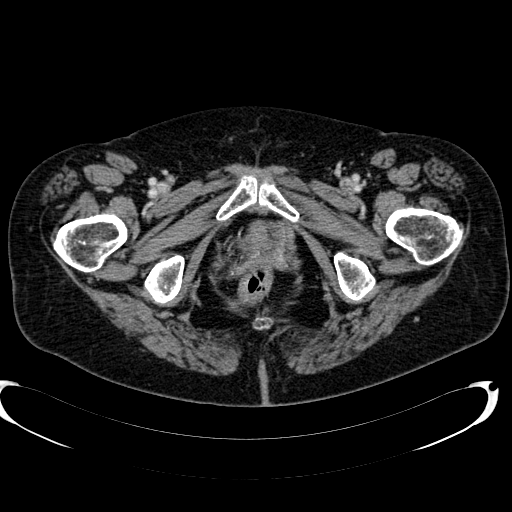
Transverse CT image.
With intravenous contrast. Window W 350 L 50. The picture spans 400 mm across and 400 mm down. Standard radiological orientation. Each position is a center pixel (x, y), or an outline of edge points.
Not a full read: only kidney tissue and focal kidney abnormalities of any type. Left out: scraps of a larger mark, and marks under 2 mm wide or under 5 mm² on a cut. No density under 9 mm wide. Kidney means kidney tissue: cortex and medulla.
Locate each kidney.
The slice lies below the level of the kidneys, by about 17 cm; no kidney tissue is cut.
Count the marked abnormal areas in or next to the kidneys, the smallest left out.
None.